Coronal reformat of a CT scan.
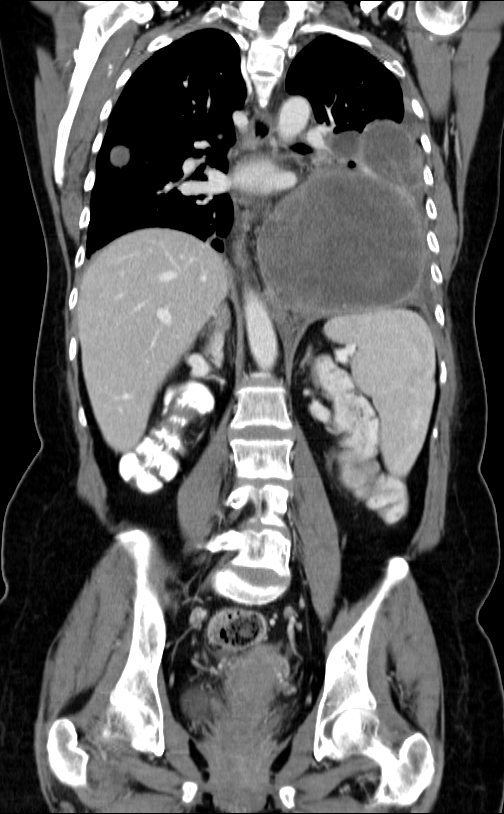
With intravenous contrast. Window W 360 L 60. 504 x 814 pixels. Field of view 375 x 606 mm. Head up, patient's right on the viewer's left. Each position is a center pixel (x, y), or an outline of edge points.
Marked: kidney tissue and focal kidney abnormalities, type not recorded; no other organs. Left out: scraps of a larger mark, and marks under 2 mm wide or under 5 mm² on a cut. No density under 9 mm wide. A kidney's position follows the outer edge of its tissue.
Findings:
Right kidney tissue: outline (216, 336) (221, 337) (223, 343) (222, 345) (222, 360) (220, 364) (216, 364) (213, 361) (211, 358) (209, 349) (210, 341). No left kidney on this image.
The right kidney shows no marked abnormality here.